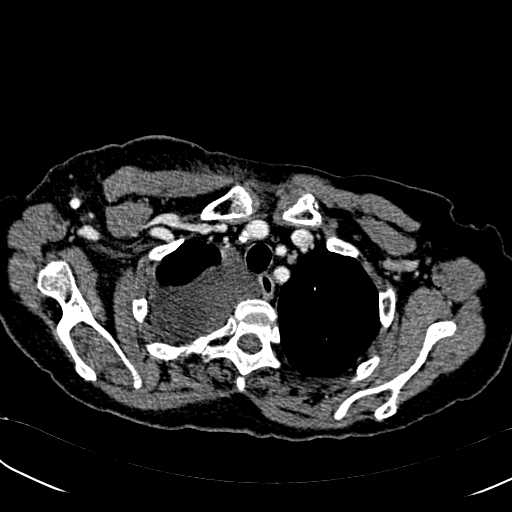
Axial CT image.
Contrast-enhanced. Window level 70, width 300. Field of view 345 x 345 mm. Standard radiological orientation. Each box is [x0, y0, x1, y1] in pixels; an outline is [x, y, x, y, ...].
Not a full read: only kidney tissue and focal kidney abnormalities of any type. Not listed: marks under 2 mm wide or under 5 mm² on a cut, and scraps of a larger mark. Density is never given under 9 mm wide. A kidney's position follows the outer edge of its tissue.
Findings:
The slice lies above the level of the kidney, by about 22 cm; no kidney tissue is cut.